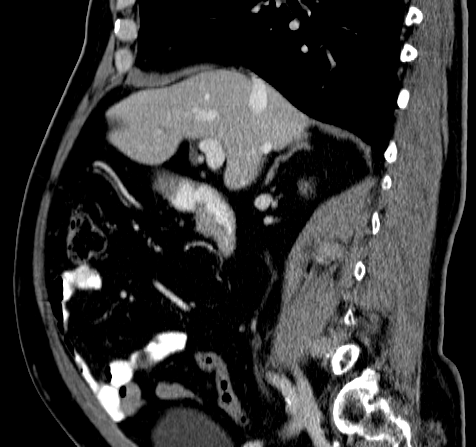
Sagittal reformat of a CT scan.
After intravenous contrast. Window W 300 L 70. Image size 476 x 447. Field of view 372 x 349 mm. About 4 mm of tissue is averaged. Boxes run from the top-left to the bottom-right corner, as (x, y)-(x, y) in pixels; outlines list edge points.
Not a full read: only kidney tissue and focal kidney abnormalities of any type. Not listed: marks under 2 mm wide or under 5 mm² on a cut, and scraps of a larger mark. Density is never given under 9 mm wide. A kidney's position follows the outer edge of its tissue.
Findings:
Right kidney (299, 182)-(310, 195).